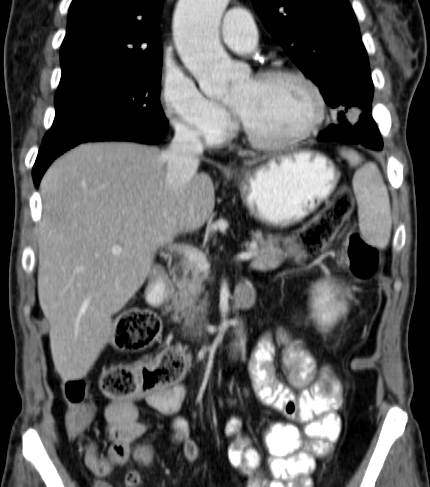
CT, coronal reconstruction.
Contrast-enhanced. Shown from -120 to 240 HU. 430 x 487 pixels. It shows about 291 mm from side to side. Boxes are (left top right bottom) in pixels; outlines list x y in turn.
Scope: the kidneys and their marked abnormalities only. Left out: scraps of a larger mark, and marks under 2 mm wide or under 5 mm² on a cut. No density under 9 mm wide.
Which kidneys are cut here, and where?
No right kidney on this image. Left kidney (309 281 350 334).
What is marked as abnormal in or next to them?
No focal abnormality is marked in the left kidney on this image.